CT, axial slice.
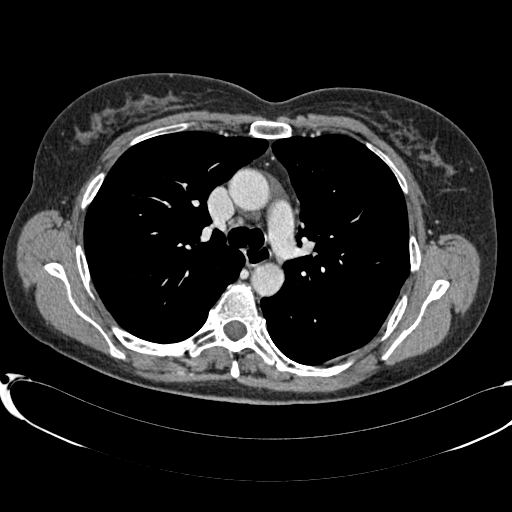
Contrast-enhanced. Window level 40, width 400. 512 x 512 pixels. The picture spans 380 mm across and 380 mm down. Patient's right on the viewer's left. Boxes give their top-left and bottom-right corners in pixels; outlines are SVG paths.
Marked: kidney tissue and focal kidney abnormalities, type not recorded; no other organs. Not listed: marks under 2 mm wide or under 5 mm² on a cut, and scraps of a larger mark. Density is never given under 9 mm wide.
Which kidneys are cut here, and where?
The slice lies above the level of the kidneys, by about 20 cm; no kidney tissue is cut.
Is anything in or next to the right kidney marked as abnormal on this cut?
No.
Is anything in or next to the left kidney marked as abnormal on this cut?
No.